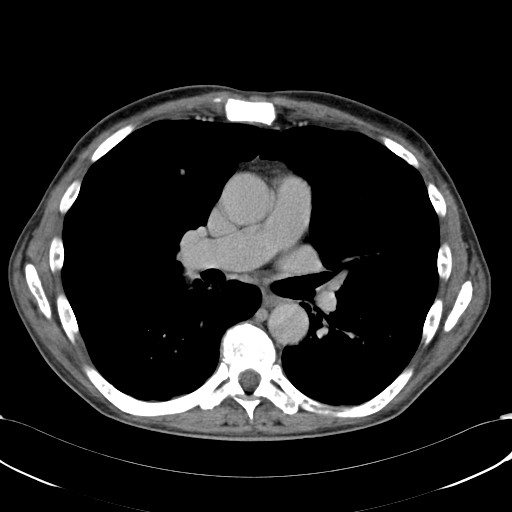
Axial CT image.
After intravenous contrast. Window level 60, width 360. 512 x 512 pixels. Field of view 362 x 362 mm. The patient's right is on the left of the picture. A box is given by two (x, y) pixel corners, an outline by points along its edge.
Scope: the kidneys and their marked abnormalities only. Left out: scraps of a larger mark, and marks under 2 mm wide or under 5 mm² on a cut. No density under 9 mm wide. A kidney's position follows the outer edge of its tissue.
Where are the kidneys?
The slice lies above the level of the kidneys, by about 14 cm; no kidney tissue is cut.
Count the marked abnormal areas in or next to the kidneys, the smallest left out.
None.